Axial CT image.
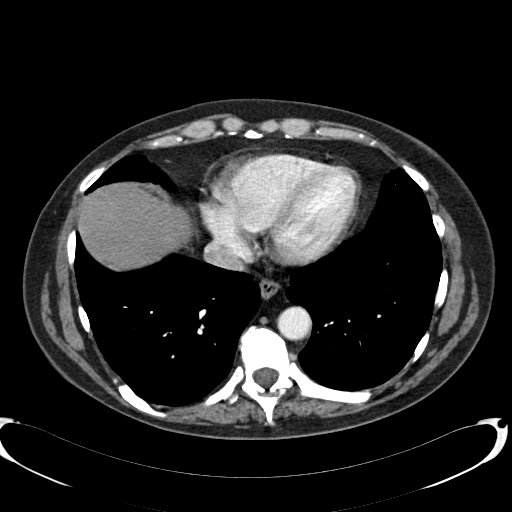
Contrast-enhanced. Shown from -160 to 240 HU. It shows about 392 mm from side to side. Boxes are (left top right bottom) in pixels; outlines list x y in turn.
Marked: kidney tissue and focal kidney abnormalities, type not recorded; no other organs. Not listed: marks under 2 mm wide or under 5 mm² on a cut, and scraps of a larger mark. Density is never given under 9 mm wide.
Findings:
The slice lies above the level of the kidneys, by about 9 cm; no kidney tissue is cut.